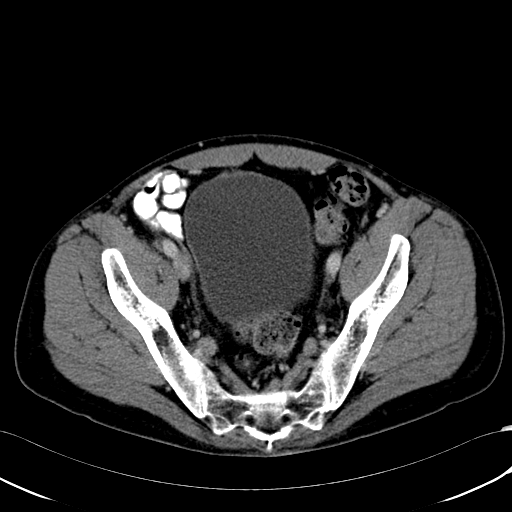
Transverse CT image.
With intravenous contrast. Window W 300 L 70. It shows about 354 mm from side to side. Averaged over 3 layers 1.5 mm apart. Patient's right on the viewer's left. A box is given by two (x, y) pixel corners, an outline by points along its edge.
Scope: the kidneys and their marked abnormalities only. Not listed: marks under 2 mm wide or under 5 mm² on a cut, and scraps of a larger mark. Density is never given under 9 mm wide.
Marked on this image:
This slice is about 11 cm below the level of the kidneys and shows no kidney.